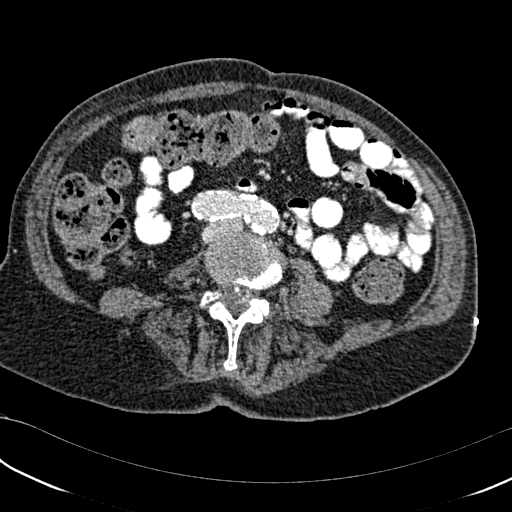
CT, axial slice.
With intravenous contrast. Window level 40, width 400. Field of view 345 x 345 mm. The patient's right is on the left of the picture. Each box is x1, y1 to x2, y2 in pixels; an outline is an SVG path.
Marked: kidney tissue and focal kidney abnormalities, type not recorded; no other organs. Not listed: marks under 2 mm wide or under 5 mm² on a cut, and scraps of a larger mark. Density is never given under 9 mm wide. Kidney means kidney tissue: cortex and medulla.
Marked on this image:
No kidney is on this slice, which lies less than 3 cm below the level of the kidney.